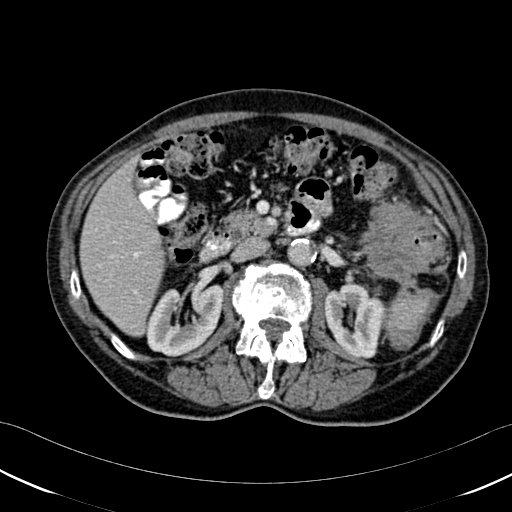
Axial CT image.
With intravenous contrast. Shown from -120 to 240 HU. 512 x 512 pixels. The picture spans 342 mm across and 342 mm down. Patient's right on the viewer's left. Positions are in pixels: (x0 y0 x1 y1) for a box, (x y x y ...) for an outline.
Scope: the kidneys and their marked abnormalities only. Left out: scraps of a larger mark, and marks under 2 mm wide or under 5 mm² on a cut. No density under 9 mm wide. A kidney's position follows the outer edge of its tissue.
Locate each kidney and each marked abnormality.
Right kidney tissue: (145 284 225 358). Left kidney tissue: (323 282 387 361), cut through its upper third.
No focal abnormality is marked in the left kidney on this image.